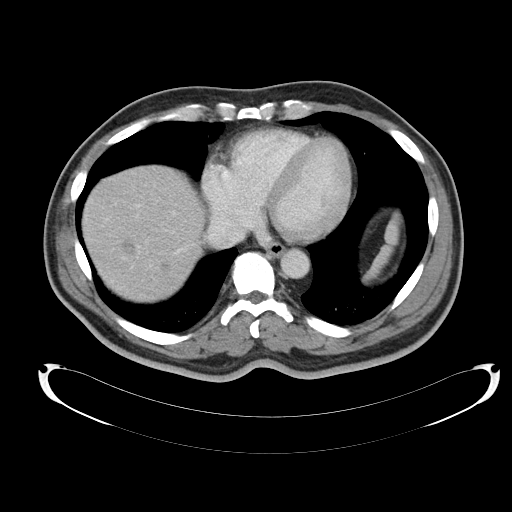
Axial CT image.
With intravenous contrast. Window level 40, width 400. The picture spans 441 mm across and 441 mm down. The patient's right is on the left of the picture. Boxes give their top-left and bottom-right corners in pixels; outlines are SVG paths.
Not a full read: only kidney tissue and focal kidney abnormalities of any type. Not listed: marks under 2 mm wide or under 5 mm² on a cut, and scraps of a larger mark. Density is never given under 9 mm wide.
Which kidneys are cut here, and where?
No kidney is on this slice, which lies about 6 cm above the level of the kidneys.
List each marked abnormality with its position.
None.